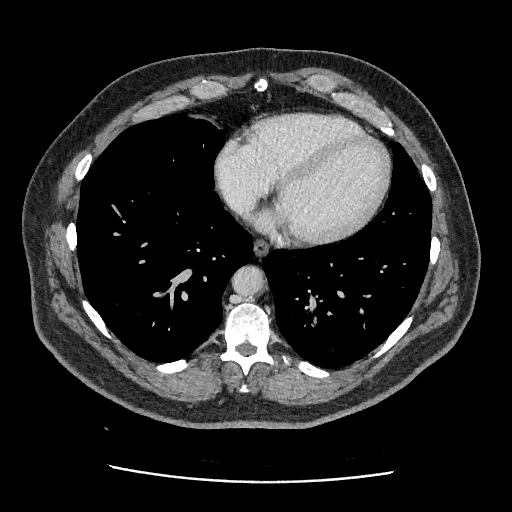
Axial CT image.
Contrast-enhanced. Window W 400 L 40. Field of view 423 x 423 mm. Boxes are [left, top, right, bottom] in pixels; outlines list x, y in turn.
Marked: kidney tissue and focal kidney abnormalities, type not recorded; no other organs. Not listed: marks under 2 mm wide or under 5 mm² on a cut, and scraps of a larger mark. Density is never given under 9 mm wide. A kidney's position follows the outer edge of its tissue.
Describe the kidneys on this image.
This slice is roughly 8 cm above the level of the kidneys and shows no kidney.